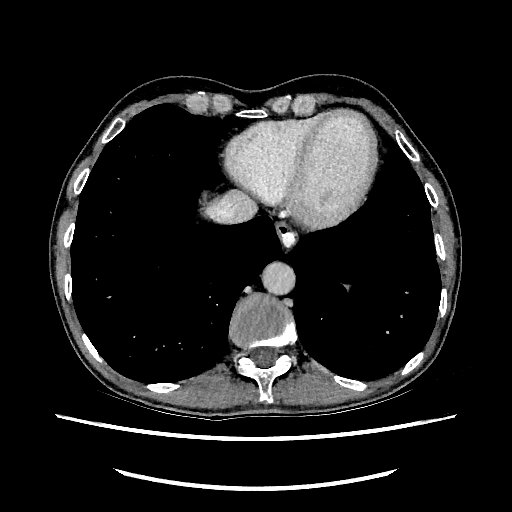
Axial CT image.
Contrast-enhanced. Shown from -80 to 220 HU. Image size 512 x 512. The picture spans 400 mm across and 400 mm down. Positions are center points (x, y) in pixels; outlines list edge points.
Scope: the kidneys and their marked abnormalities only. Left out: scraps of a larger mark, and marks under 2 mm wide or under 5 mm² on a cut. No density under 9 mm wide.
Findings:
The slice lies above the level of the kidneys, by less than 3 cm; no kidney tissue is cut.